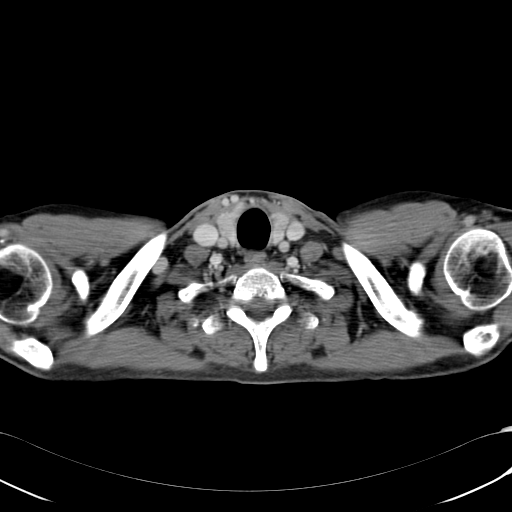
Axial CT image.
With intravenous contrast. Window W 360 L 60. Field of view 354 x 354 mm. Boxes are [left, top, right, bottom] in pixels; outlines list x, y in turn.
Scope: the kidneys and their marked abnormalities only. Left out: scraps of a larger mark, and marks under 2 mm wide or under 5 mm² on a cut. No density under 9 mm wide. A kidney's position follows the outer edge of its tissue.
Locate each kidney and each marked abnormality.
No kidney is on this slice, which lies roughly 31 cm above the level of the kidneys.